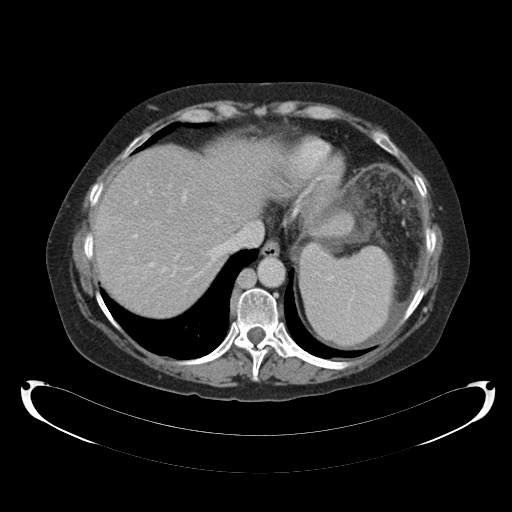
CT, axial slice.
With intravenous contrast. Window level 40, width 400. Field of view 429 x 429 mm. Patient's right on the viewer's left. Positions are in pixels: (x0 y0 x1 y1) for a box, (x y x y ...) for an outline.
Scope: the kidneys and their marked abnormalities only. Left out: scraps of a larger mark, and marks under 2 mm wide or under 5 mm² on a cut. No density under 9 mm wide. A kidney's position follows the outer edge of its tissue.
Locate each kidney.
This slice is about 5 cm above the level of the kidney and shows no kidney.
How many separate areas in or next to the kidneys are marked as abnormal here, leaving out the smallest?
None.